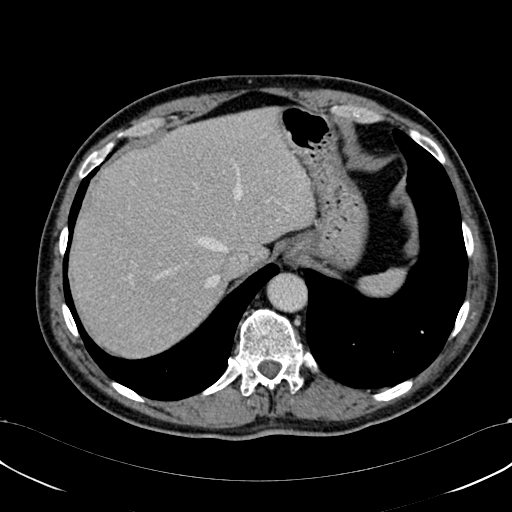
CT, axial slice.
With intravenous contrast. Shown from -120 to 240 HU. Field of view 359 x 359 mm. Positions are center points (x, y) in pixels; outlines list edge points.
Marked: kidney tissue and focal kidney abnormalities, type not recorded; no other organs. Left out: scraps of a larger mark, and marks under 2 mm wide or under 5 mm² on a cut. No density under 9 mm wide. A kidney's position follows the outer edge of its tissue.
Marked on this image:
No kidney is on this slice, which lies about 5 cm above the level of the kidneys.